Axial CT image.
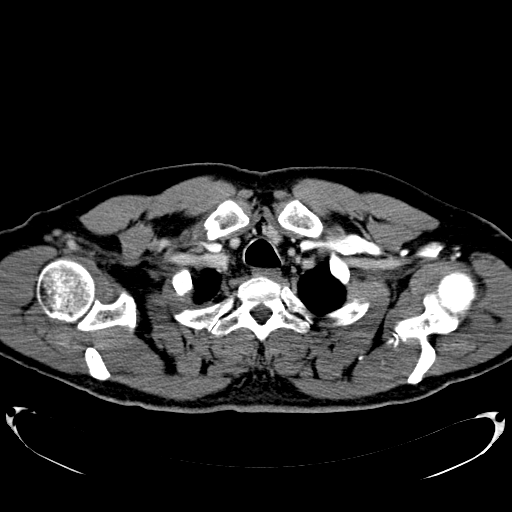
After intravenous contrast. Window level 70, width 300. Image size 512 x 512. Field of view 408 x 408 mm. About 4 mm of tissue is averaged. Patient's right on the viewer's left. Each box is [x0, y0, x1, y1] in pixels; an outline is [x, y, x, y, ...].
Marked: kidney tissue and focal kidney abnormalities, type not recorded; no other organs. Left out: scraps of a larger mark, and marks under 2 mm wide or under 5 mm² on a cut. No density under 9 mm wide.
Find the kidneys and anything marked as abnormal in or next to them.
No kidney is on this slice, which lies about 29 cm above the level of the kidneys.